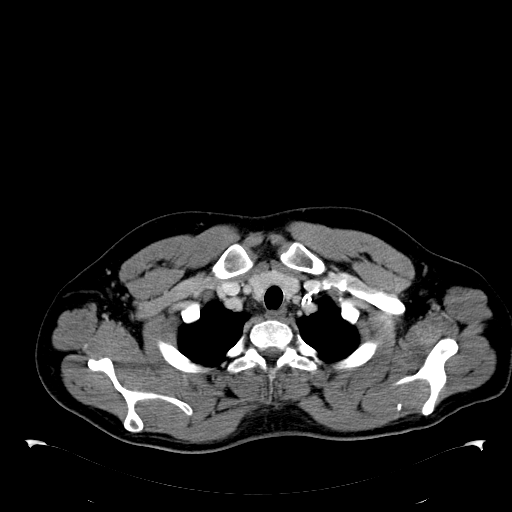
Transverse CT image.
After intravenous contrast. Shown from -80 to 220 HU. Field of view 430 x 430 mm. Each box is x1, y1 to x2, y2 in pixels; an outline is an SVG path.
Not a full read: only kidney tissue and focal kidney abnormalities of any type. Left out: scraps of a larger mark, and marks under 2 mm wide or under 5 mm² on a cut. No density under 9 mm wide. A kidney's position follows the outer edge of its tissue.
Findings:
No kidney is on this slice, which lies roughly 25 cm above the level of the kidneys.